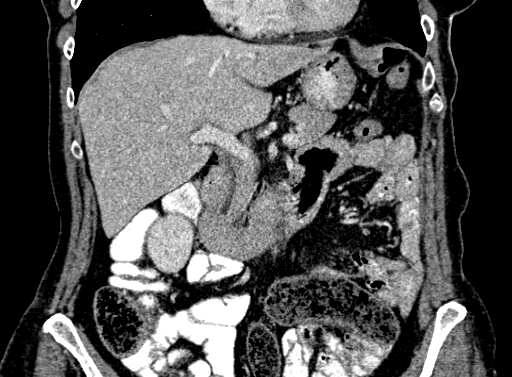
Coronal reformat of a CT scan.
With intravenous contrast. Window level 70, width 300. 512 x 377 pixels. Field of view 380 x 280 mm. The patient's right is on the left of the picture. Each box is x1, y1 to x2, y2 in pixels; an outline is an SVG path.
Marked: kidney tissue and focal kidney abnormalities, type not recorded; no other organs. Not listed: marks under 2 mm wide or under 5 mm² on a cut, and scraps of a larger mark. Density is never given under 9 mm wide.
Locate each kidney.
Right kidney tissue: x1=148 y1=215 x2=196 y2=275. No left kidney on this image.
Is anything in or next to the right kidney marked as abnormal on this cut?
No. No focal abnormality is marked in the right kidney on this image.
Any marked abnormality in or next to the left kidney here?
No.